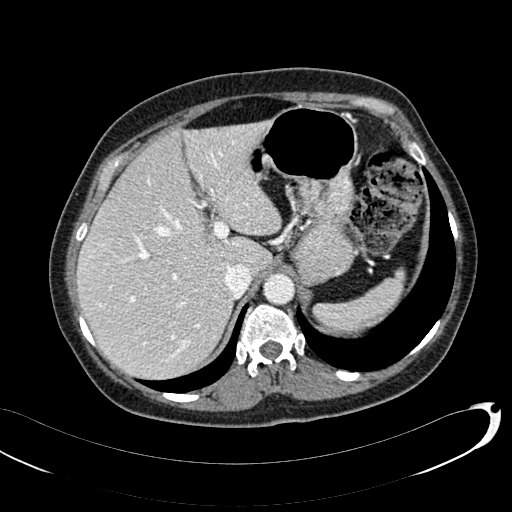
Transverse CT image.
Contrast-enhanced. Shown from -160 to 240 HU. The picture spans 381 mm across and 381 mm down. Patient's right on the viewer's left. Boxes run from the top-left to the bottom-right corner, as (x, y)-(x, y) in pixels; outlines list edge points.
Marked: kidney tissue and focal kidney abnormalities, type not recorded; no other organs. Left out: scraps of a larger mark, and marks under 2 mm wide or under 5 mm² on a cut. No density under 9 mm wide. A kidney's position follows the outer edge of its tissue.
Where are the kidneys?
The slice lies above the level of the kidneys, by roughly 3 cm; no kidney tissue is cut.
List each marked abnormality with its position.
None.